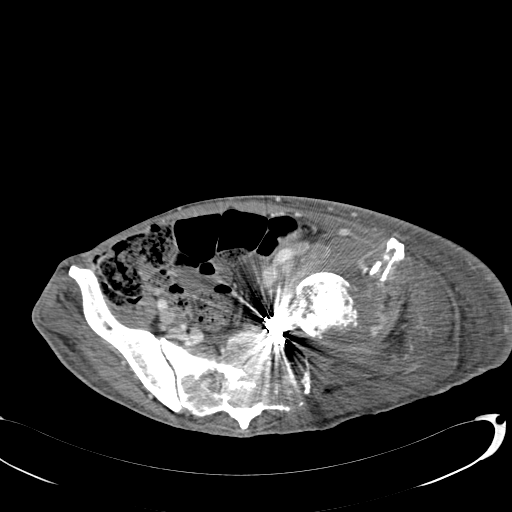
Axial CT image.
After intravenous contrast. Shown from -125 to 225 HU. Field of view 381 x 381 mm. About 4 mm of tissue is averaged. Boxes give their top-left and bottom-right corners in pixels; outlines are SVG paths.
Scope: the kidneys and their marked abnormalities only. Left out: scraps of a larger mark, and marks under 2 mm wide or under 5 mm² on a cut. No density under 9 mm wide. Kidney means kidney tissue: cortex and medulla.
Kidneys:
The slice lies below the level of the kidney, by about 6 cm; no kidney tissue is cut.